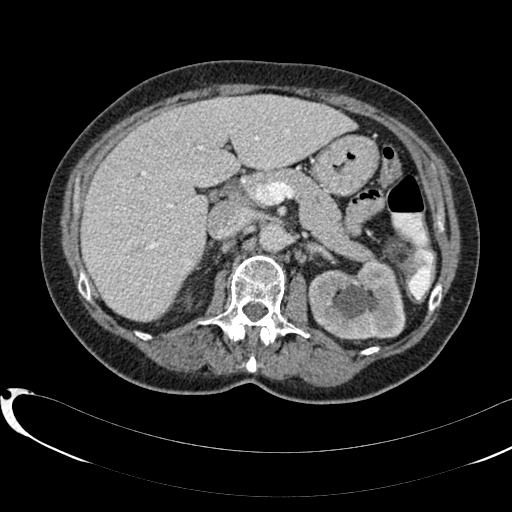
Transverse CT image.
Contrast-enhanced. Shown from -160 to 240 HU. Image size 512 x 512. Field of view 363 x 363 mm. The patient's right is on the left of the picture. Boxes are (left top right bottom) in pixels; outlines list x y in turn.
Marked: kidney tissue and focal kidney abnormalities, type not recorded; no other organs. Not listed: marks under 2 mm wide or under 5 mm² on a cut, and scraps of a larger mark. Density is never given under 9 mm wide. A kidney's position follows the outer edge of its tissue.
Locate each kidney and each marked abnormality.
The right kidney ends at about this level. Left kidney tissue: (308 260 407 342).
No focal abnormality is marked in the left kidney on this image.